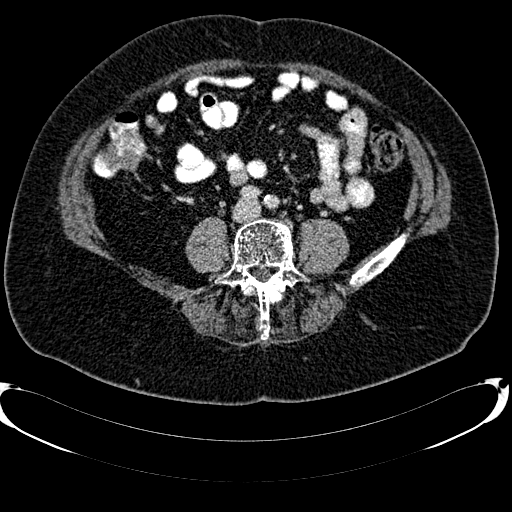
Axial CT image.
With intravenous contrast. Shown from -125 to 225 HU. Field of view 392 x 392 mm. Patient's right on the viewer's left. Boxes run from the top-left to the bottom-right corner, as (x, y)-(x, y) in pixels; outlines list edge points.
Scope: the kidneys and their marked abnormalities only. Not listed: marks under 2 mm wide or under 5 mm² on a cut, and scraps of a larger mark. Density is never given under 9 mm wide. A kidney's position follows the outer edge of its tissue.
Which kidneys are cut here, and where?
No kidney is on this slice, which lies less than 3 cm below the level of the kidneys.
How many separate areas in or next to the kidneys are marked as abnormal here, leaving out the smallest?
None.